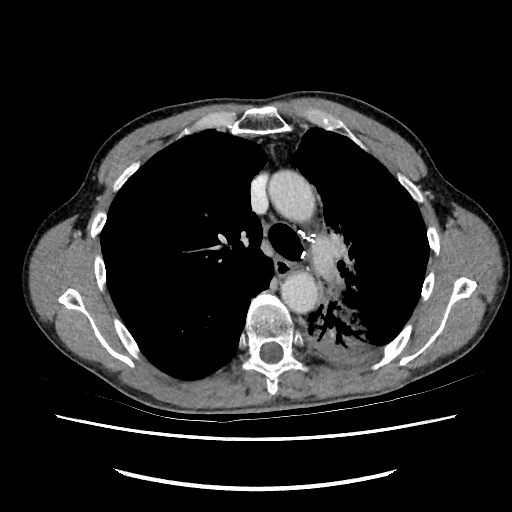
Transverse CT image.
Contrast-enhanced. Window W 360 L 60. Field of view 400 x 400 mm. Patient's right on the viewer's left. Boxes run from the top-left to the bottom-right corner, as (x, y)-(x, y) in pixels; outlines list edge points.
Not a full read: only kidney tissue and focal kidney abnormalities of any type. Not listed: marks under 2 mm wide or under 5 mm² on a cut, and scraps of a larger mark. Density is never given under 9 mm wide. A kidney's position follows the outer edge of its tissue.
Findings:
The slice lies above the level of the kidneys, by roughly 18 cm; no kidney tissue is cut.